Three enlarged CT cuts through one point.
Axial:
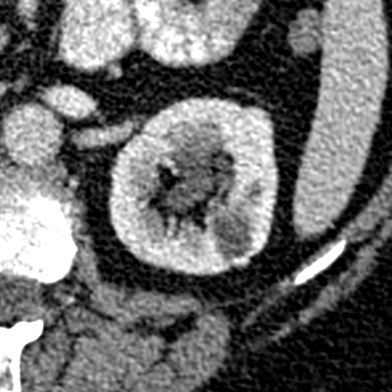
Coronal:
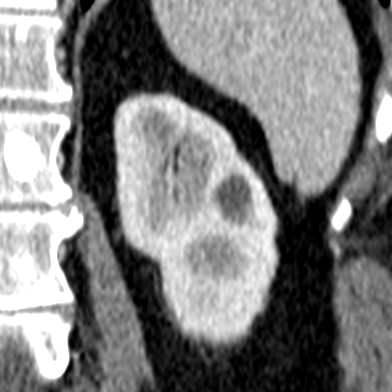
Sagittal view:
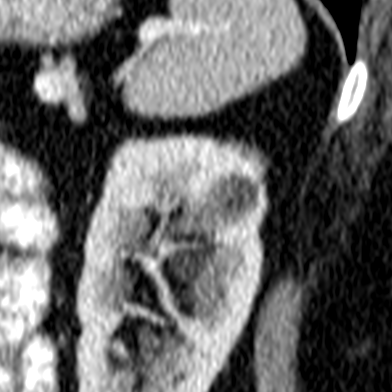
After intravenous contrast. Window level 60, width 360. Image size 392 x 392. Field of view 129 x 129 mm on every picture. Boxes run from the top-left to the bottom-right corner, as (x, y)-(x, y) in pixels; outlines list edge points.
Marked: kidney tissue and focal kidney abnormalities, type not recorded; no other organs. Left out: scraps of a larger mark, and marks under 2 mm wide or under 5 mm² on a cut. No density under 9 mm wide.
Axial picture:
Left kidney tissue: outline (192, 97) (222, 97) (225, 98) (228, 103) (236, 103) (246, 108) (256, 108) (260, 111) (265, 111) (265, 114) (270, 119) (270, 125) (273, 130) (273, 164) (276, 168) (276, 191) (273, 195) (273, 210) (270, 216) (270, 229) (268, 231) (268, 239) (265, 243) (265, 248) (259, 251) (245, 267) (232, 267) (225, 272) (212, 272) (208, 275) (192, 275) (189, 272) (176, 272) (166, 267) (155, 267) (152, 262) (130, 253) (125, 242) (112, 227) (112, 215) (109, 210) (114, 160) (122, 154) (130, 141) (143, 131) (149, 119) (154, 114) (160, 113) (175, 105) (185, 103).
| Finding | Site and notes | Size | Density | Location |
|---|---|---|---|---|
| abnormality, left kidney | posterolateral part | 17 by 15 mm | attenuation near 20 HU, darker than the nearby kidney tissue (about 145 HU) | (208, 207)-(256, 261) |
| abnormality, left kidney | lateral part | 6 by 6 mm | - | (245, 178)-(265, 200) |
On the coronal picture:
Left kidney tissue: outline (143, 89) (156, 92) (164, 91) (176, 98) (181, 98) (189, 106) (203, 112) (211, 117) (216, 124) (222, 126) (230, 136) (235, 150) (263, 182) (270, 200) (276, 227) (276, 265) (273, 279) (268, 289) (264, 307) (253, 321) (248, 331) (243, 336) (225, 344) (216, 344) (201, 336) (192, 335) (176, 320) (165, 294) (162, 269) (150, 255) (132, 244) (125, 233) (122, 223) (120, 193) (118, 188) (116, 117) (124, 101) (131, 94) (138, 93).
| Finding | Site and notes | Size | Density | Location |
|---|---|---|---|---|
| abnormality, left kidney | upper pole | 14 by 11 mm | - | (137, 110)-(176, 150) |
| abnormality, left kidney | lateral part | 17 by 14 mm | - | (209, 169)-(258, 223) |
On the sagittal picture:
Left kidney tissue: outline (181, 136) (194, 136) (198, 139) (208, 139) (218, 145) (230, 145) (241, 152) (251, 154) (259, 164) (263, 186) (267, 191) (267, 213) (262, 219) (259, 228) (262, 255) (261, 278) (256, 288) (248, 319) (241, 328) (240, 334) (235, 341) (227, 361) (222, 365) (206, 391) (80, 391) (79, 374) (76, 369) (76, 350) (84, 333) (84, 327) (76, 313) (76, 292) (84, 271) (84, 251) (87, 245) (90, 225) (95, 208) (104, 195) (112, 162) (116, 154) (130, 143) (151, 142) (155, 139) (176, 139) (partly outside the picture).
| Finding | Site and notes | Size | Density | Location |
|---|---|---|---|---|
| abnormality, left kidney | posterior part | 17 by 17 mm | - | (207, 169)-(261, 223) |
Axial (208, 207)-(256, 261), coronal (209, 169)-(258, 223) and sagittal (207, 169)-(261, 223) show the same abnormality: left kidney, posterolateral part, at the junction of the interpolar region and upper pole, transverse 15 mm, AP 16 mm, craniocaudal 16 mm.